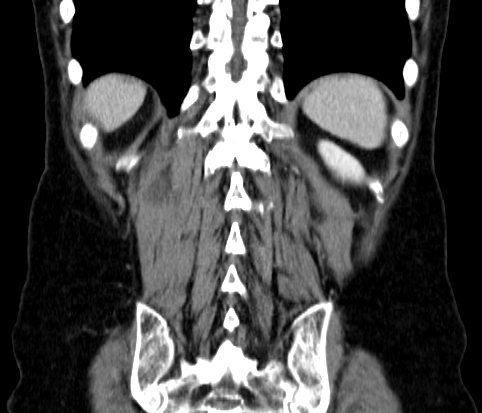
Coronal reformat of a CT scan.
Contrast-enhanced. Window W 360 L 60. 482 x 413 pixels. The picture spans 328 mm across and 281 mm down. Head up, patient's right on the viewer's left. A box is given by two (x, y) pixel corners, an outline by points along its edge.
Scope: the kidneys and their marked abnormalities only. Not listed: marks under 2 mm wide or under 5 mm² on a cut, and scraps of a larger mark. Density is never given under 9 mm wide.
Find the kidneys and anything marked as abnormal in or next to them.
The right kidney is not seen on this cut. The left renal parenchyma is at (318, 138)-(367, 183).
The left kidney shows no marked focal lesion here.